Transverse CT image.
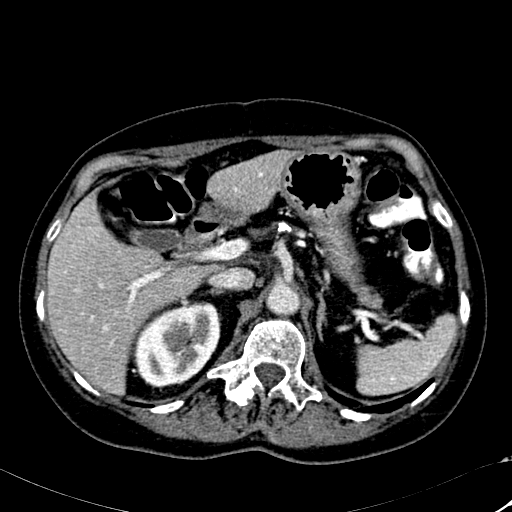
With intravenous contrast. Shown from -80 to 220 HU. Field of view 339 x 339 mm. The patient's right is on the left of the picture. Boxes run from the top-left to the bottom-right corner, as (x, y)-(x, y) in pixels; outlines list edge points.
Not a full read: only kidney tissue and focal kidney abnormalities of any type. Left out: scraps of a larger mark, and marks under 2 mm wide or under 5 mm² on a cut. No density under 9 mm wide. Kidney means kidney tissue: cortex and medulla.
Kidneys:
Right kidney tissue: outline (195, 304) (209, 304) (213, 309) (215, 307) (220, 325) (220, 336) (218, 338) (218, 342) (215, 349) (213, 350) (204, 366) (189, 379) (177, 383) (154, 386) (143, 377) (137, 363) (137, 348) (140, 336) (146, 327) (159, 316); the slice crosses its upper third. The left kidney is not seen on this cut.